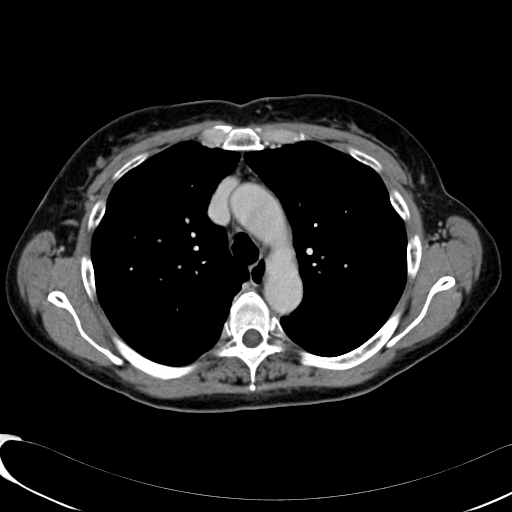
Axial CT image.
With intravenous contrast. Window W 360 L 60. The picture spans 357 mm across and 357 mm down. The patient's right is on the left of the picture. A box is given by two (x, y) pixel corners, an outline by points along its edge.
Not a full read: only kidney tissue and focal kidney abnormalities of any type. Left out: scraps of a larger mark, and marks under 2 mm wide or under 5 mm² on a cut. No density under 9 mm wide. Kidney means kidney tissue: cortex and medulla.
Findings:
This slice is about 18 cm above the level of the kidneys and shows no kidney.